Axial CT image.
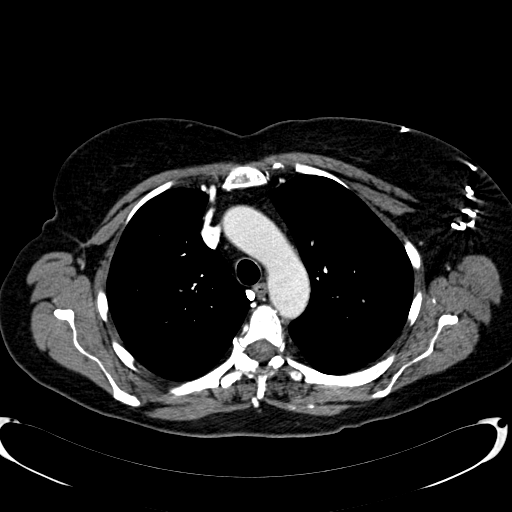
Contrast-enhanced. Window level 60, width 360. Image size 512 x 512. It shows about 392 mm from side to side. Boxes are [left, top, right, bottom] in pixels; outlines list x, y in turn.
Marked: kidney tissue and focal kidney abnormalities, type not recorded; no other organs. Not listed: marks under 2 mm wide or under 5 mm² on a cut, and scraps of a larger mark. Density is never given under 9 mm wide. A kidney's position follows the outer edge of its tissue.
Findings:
The slice lies above the level of the kidneys, by about 22 cm; no kidney tissue is cut.